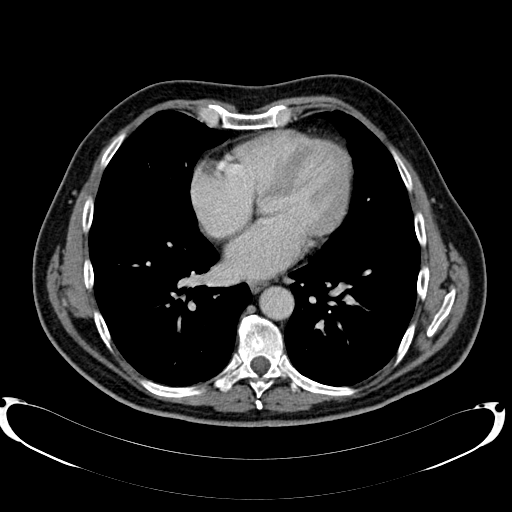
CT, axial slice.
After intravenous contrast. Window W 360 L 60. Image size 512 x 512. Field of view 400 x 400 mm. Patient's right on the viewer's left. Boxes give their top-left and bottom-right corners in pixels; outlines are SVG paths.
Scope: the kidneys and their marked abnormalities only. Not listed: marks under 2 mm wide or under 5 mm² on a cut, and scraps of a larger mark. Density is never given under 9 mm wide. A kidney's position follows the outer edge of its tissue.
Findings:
This slice is roughly 8 cm above the level of the kidneys and shows no kidney.